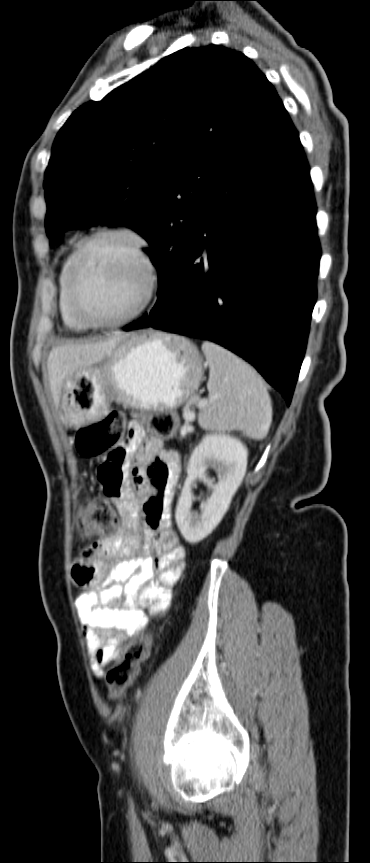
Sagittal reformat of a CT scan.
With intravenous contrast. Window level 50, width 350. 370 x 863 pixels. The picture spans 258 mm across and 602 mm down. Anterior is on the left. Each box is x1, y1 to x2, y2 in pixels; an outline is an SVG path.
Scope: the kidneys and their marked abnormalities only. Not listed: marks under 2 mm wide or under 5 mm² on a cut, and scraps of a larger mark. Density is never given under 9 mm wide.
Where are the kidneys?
Left kidney tissue: x1=173 y1=432 x2=249 y2=547.
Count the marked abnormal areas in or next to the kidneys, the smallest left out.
None to list on this cut.